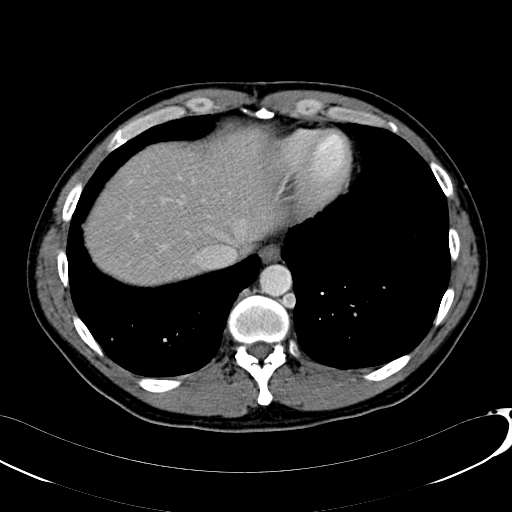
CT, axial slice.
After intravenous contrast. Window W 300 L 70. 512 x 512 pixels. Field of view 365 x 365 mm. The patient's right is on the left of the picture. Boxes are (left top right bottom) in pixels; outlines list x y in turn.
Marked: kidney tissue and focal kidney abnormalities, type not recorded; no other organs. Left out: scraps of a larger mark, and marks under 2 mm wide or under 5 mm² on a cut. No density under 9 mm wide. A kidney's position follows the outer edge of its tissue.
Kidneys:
This slice is roughly 5 cm above the level of the kidneys and shows no kidney.